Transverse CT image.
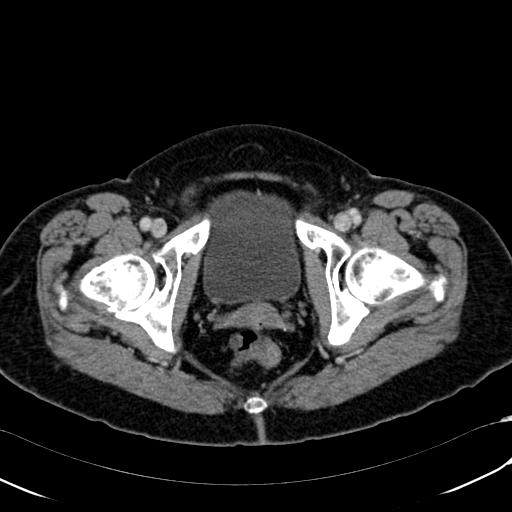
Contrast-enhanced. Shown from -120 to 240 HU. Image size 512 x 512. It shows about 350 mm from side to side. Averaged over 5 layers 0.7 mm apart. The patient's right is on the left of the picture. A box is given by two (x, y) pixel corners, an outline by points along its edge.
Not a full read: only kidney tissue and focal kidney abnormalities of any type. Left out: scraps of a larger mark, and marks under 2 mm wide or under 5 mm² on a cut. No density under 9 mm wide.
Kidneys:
No kidney is on this slice, which lies about 16 cm below the level of the kidneys.